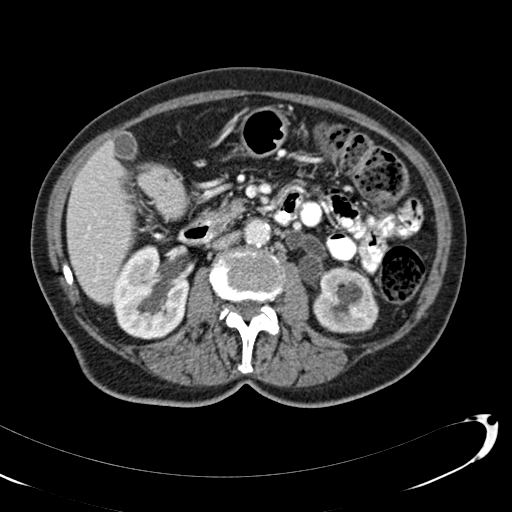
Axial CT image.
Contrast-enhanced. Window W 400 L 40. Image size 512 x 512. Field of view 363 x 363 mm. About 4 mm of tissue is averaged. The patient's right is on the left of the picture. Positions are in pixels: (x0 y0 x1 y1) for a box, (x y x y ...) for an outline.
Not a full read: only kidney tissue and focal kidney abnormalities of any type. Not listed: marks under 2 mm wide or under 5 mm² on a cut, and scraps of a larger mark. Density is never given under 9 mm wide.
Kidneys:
Right kidney tissue: (111 245 191 342). Left kidney (311 266 380 335).
No lesion is recorded in the left kidney on this cut.